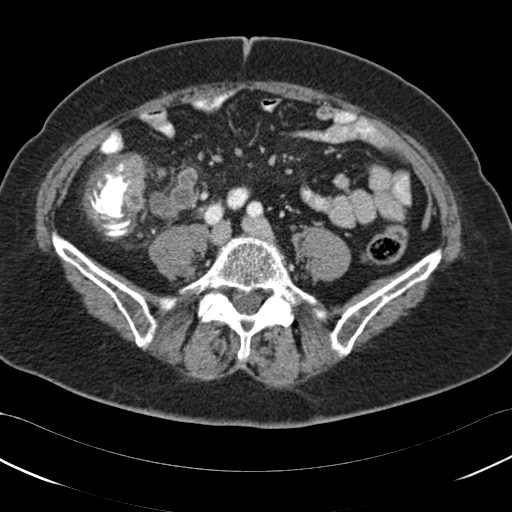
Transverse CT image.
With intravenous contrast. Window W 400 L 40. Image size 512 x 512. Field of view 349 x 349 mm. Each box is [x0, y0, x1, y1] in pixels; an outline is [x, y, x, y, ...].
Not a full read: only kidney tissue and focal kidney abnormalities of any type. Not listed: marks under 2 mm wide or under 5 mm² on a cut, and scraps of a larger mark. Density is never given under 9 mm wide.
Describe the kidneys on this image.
The slice lies below the level of the kidneys, by roughly 3 cm; no kidney tissue is cut.